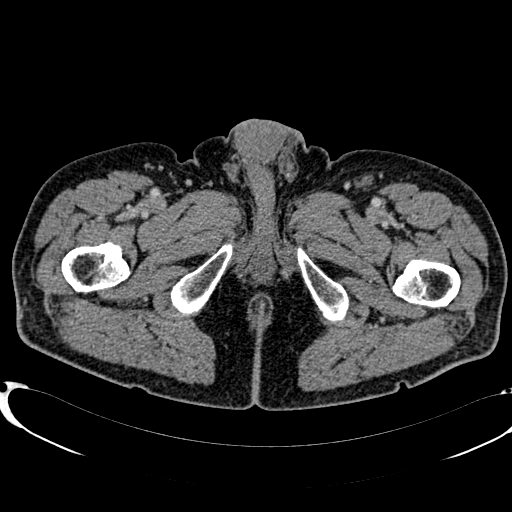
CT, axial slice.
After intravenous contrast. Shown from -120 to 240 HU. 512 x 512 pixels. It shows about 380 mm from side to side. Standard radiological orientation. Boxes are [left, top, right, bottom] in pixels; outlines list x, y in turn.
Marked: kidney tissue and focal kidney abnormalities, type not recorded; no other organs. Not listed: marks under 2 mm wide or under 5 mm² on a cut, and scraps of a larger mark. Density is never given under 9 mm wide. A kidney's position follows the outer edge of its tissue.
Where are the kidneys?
The slice lies below the level of the kidney, by roughly 21 cm; no kidney tissue is cut.
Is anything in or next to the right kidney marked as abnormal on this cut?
No.
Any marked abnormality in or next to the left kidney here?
No.